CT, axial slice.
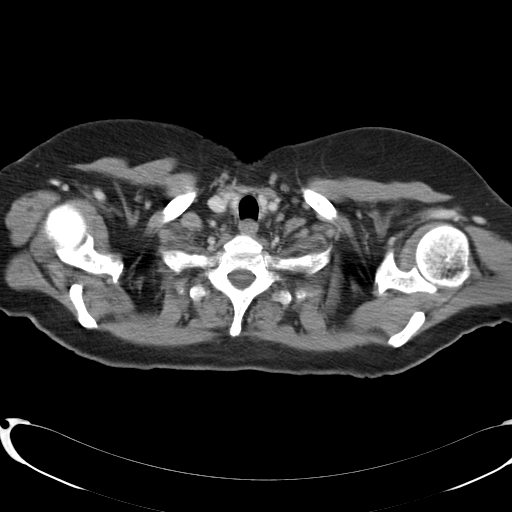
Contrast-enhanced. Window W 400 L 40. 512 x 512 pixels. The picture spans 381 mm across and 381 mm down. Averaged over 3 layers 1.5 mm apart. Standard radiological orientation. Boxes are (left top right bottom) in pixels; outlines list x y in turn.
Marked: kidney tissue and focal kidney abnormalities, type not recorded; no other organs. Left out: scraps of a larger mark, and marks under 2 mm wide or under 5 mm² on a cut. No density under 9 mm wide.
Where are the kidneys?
No kidney is on this slice, which lies roughly 25 cm above the level of the kidneys.
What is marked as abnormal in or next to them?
None.